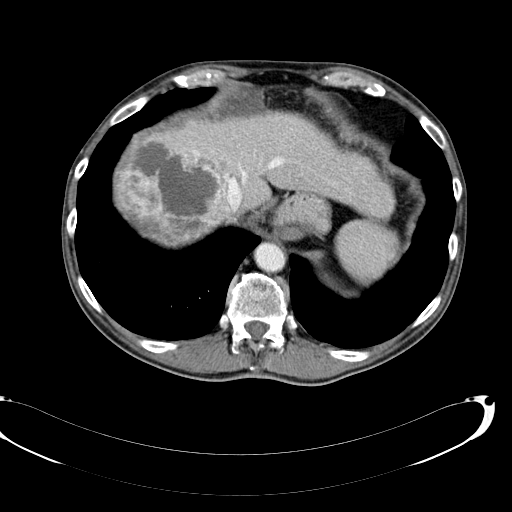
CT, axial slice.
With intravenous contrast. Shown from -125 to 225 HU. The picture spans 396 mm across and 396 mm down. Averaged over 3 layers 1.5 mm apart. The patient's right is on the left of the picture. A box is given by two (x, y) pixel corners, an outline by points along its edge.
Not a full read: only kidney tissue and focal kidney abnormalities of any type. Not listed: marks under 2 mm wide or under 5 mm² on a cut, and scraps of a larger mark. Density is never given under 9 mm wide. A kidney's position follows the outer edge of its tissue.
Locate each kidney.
The slice lies above the level of the kidney, by about 3 cm; no kidney tissue is cut.
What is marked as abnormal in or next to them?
None.